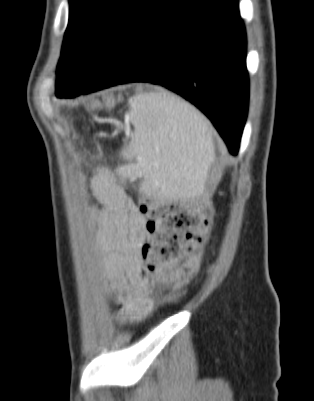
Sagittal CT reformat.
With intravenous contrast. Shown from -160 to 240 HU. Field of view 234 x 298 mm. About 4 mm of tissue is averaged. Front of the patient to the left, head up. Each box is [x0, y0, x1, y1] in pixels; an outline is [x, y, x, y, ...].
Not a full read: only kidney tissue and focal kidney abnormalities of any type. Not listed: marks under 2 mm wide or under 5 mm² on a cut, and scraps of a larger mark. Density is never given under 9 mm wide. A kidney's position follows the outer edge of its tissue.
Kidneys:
On the left, this cut meets only the focal abnormality; it joins the kidney tissue on other slices.
3.2 x 1.1 cm focal abnormality of the left kidney, outline [217, 145, 223, 145, 224, 147, 221, 148, 226, 150, 228, 158, 227, 164, 220, 166, 223, 167, 222, 170, 224, 172, 219, 180, 218, 185, 209, 186, 206, 183, 209, 178, 209, 174, 208, 173, 211, 169, 214, 169, 219, 167, 217, 166, 217, 156, 220, 154, 220, 153, 218, 151]; attenuation near 70 HU.